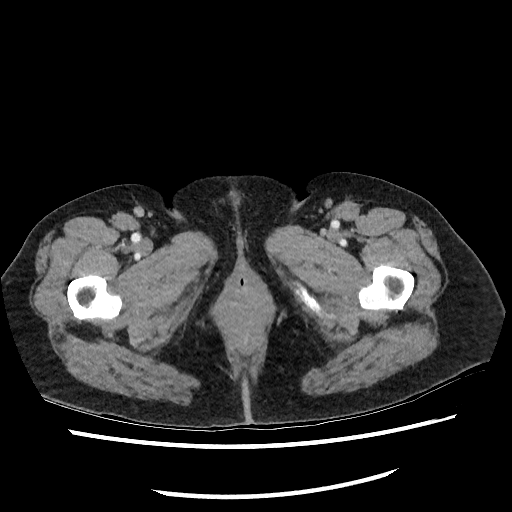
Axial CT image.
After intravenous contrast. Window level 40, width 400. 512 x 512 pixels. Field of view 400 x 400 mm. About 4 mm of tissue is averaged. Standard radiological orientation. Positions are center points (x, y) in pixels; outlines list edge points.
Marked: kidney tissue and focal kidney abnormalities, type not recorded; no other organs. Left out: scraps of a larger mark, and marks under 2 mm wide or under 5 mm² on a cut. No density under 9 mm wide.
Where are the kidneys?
The slice lies below the level of the kidneys, by roughly 20 cm; no kidney tissue is cut.
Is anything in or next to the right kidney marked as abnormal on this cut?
No.
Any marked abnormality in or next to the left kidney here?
No.